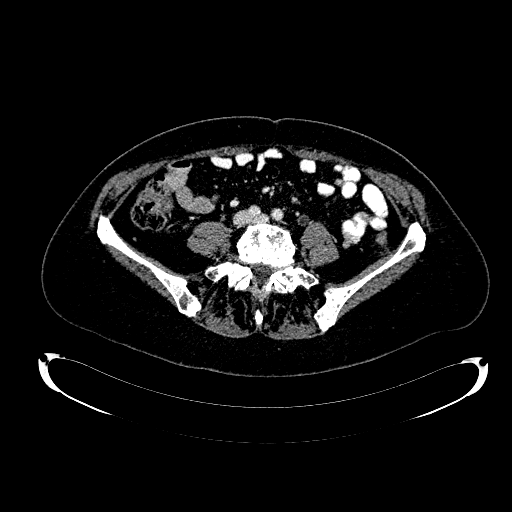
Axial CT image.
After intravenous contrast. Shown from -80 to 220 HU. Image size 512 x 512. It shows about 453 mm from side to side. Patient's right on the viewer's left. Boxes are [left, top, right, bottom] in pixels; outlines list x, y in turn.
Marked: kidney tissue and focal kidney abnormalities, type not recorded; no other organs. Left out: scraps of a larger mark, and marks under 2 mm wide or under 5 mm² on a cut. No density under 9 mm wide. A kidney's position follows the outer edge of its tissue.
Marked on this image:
No kidney is on this slice, which lies less than 3 cm below the level of the kidneys.